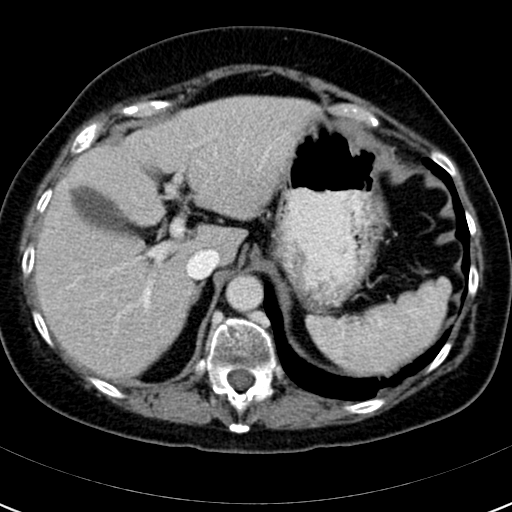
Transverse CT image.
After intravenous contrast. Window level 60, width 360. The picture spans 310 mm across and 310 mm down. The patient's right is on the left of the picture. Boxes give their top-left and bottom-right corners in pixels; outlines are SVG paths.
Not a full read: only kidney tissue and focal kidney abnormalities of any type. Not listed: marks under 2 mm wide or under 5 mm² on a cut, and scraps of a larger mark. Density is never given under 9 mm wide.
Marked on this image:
This slice is less than 3 cm above the level of the kidneys and shows no kidney.